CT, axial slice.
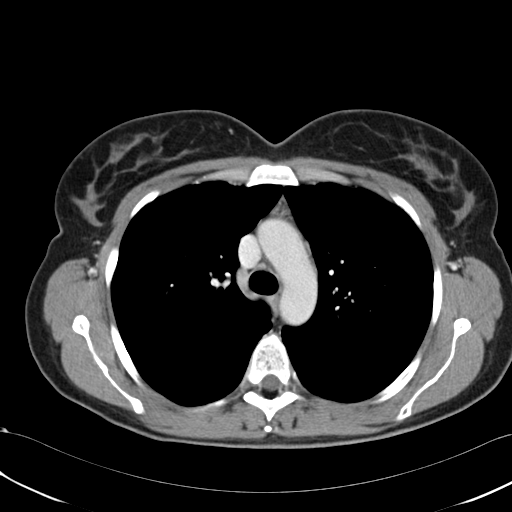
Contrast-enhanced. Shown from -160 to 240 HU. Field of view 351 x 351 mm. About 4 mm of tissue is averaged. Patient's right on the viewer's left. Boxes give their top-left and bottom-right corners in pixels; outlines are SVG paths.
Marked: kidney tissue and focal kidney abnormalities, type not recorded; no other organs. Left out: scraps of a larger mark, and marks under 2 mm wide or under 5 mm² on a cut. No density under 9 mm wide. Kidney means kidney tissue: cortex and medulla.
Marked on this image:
No kidney is on this slice, which lies roughly 15 cm above the level of the kidneys.